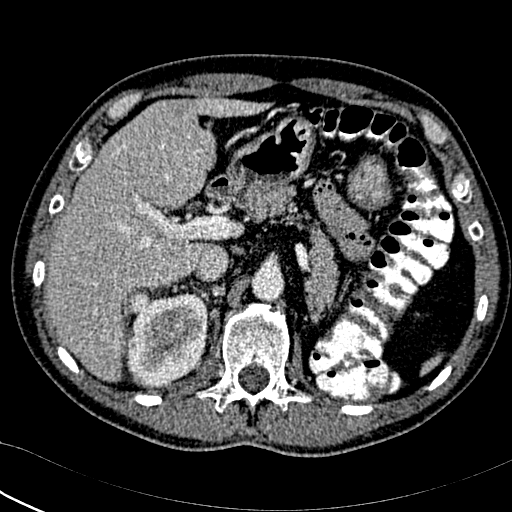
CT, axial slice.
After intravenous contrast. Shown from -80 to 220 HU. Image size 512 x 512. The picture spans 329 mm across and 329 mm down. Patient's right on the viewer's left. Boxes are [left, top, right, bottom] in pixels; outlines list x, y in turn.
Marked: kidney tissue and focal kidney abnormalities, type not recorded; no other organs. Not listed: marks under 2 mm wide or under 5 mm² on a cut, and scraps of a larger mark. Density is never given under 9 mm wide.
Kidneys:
Right kidney tissue: outline [138, 294, 146, 295, 149, 301, 177, 298, 178, 298, 176, 296, 181, 295, 195, 295, 196, 297, 200, 298, 206, 305, 206, 326, 208, 328, 208, 332, 206, 339, 206, 337, 205, 337, 205, 347, 202, 351, 202, 355, 199, 361, 185, 376, 180, 377, 168, 384, 159, 386, 163, 387, 144, 387, 144, 385, 139, 384, 134, 379, 129, 368, 130, 341, 131, 337, 134, 336, 134, 323, 137, 318, 131, 310, 131, 303], at the level of its upper third. The left kidney is absent.
Right renal focal abnormality, at [163, 308, 175, 323]; seen only at its margin on this cut.